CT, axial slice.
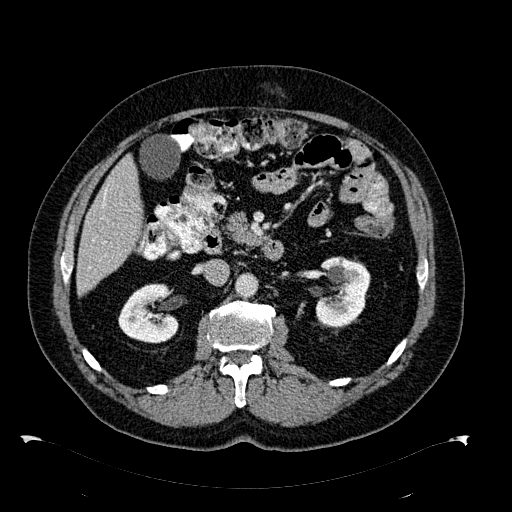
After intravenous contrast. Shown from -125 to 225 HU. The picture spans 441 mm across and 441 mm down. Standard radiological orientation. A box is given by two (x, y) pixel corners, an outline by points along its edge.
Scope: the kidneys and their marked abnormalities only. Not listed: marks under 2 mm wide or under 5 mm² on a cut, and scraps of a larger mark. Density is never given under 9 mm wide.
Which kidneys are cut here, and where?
Right kidney tissue: outline (149, 284) (165, 284) (168, 288) (168, 294) (164, 298) (162, 298) (160, 301) (148, 304) (146, 306) (146, 311) (152, 313) (151, 321) (158, 324) (162, 322) (166, 317) (171, 316) (176, 319) (176, 323) (178, 324) (178, 330) (176, 331) (174, 336) (168, 340) (161, 342) (150, 342) (131, 338) (122, 330) (120, 326) (120, 321) (118, 319) (120, 318) (122, 309) (129, 298) (137, 290) (145, 286) (148, 286); the slice crosses its middle third. Left kidney tissue: outline (330, 258) (339, 258) (339, 261) (341, 263) (342, 263) (344, 259) (359, 262) (360, 264) (366, 267) (370, 277) (369, 287) (366, 295) (365, 307) (363, 308) (360, 315) (353, 322) (339, 327) (325, 325) (320, 322) (317, 317) (316, 311) (317, 303) (320, 298) (326, 298) (328, 302) (333, 302) (339, 300) (345, 295) (345, 272) (334, 265) (330, 265) (327, 269) (322, 267) (323, 262).
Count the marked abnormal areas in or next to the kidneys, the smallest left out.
One.
1.8 x 1.4 cm focal lesion of the left kidney, anterior part, at (326, 264)-(347, 283); attenuation near 10 HU, darker than the nearby kidney tissue (about 135 HU).
The right kidney shows no marked focal lesion here.